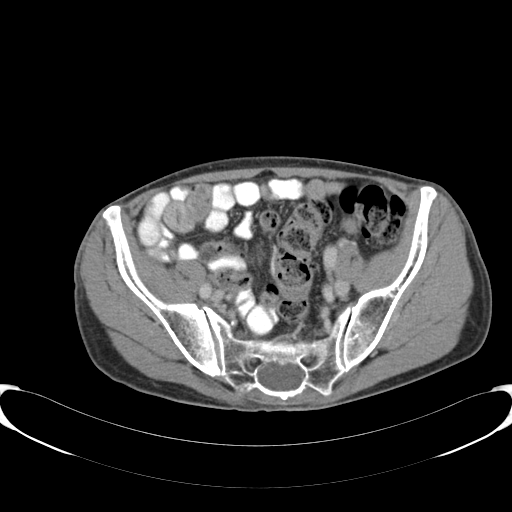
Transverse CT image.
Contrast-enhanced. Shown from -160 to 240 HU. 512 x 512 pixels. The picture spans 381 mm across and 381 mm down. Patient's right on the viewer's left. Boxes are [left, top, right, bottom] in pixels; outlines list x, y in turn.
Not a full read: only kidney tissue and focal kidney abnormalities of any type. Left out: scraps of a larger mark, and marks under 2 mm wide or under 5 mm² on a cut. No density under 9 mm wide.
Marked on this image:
No kidney is on this slice, which lies roughly 6 cm below the level of the kidneys.